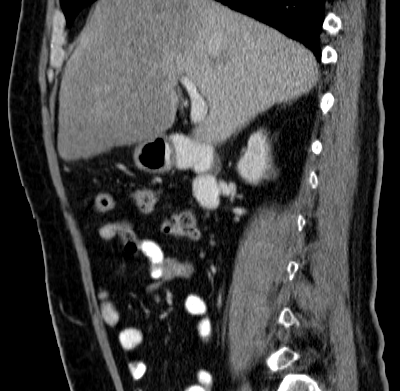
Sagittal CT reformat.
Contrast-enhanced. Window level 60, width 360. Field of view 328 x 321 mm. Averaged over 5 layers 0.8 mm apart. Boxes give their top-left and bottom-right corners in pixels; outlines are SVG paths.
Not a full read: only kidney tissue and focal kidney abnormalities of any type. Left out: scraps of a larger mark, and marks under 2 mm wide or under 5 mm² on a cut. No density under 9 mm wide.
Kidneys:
Right kidney tissue: outline M257 132H263L266 137L270 149L269 160L274 165L268 166L265 169L263 174L264 177L260 181L257 183H251L241 176L239 172V162L247 147L248 141Z.
The right kidney has a focal lesion of 1.2 x 1.0 cm, posterior part, at x1=263 y1=166 x2=279 y2=180; about 15 HU inside, darker than the nearby kidney tissue (about 120 HU).